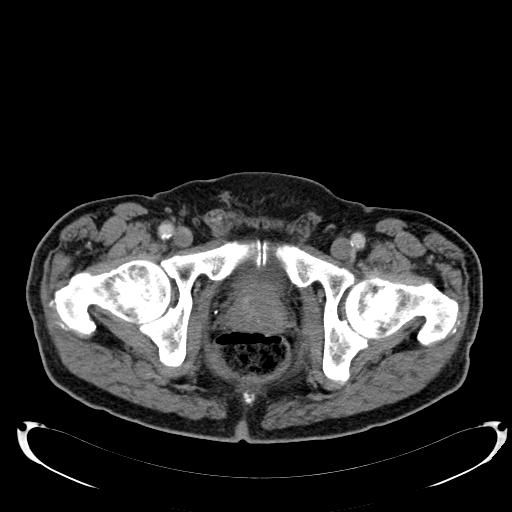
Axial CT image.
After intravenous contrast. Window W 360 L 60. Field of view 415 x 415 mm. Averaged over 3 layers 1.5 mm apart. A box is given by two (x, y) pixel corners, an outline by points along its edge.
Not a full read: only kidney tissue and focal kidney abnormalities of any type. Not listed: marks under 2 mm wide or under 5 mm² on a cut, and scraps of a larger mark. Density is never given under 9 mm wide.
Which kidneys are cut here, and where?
This slice is roughly 18 cm below the level of the kidneys and shows no kidney.
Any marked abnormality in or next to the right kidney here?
No.
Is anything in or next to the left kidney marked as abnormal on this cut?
No.